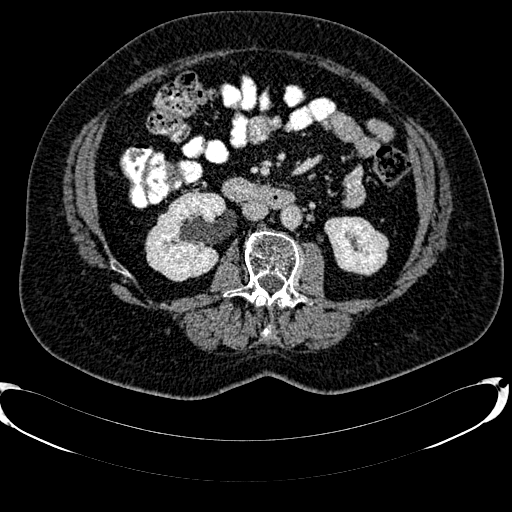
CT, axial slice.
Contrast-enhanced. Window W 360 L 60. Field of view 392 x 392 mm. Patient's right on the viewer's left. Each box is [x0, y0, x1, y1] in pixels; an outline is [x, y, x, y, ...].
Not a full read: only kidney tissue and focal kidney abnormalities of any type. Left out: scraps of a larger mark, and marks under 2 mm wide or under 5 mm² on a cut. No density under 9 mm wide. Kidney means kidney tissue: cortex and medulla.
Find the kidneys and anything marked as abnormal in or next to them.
Right kidney [144, 191, 227, 283]; the slice crosses its mid portion. Left kidney [324, 215, 391, 276], cut through its lower pole.
No lesion is recorded in either kidney on this cut.